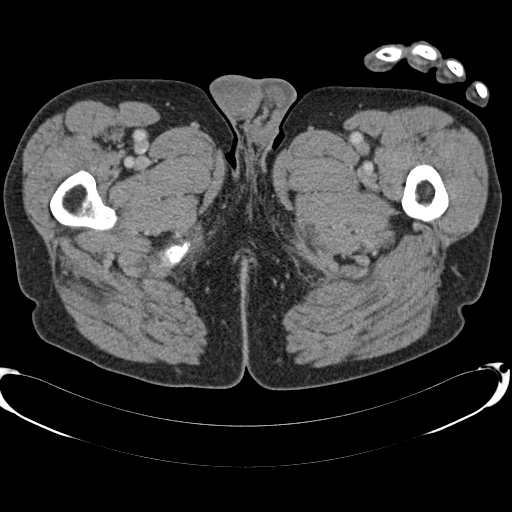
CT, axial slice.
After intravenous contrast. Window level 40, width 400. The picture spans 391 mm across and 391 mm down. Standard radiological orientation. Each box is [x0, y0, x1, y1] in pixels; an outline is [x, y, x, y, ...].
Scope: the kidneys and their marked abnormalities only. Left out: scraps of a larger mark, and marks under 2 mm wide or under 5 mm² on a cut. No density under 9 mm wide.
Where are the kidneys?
This slice is about 25 cm below the level of the kidneys and shows no kidney.
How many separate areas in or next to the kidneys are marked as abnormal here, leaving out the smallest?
None.